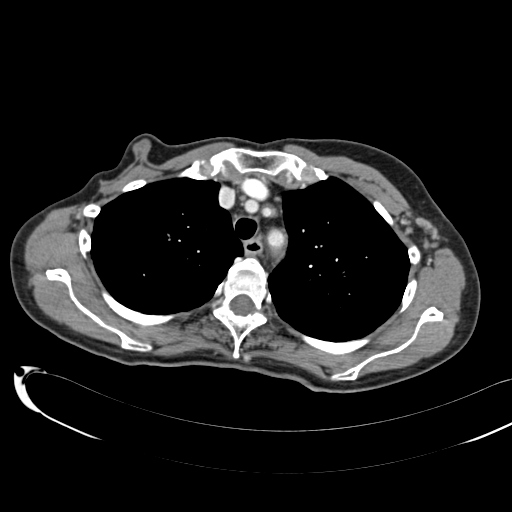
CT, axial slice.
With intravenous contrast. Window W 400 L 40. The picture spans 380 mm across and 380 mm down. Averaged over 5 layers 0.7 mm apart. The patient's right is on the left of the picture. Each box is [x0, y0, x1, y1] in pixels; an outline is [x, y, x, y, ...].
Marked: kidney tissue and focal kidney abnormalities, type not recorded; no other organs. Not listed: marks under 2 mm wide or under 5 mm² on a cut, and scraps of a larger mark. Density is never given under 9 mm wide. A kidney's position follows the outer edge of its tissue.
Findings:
No kidney is on this slice, which lies roughly 18 cm above the level of the kidneys.